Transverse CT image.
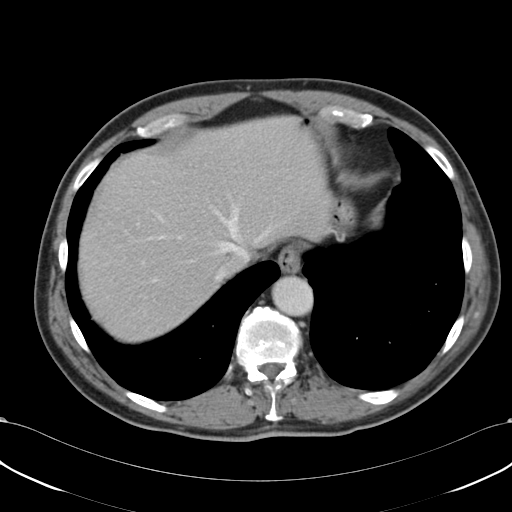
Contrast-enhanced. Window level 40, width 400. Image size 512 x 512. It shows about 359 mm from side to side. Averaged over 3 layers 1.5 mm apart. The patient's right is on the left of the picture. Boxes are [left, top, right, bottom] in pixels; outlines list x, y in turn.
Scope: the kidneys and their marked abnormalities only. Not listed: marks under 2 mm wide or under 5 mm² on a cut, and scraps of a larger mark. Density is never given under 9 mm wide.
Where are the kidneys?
The slice lies above the level of the kidneys, by about 6 cm; no kidney tissue is cut.
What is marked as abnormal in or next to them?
None.